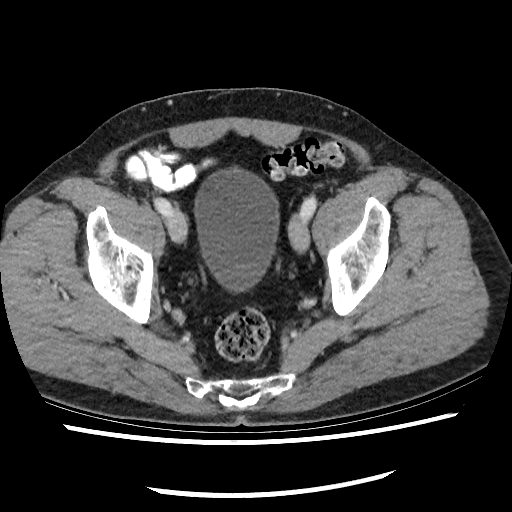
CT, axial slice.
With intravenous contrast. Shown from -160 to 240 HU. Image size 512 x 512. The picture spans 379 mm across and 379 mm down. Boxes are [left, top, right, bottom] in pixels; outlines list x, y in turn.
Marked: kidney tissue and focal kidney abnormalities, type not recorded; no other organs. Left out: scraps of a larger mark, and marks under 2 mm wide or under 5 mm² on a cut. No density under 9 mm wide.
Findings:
This slice is roughly 15 cm below the level of the kidneys and shows no kidney.